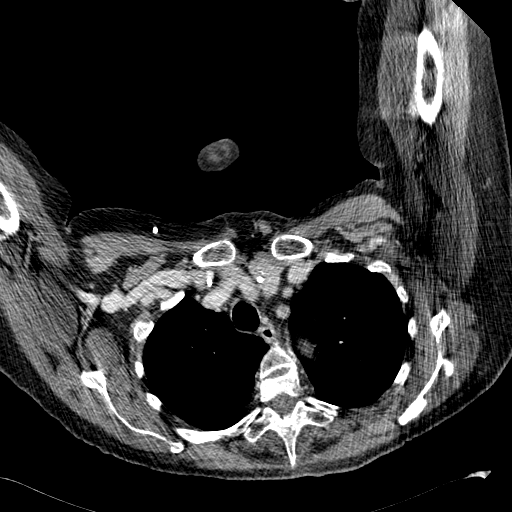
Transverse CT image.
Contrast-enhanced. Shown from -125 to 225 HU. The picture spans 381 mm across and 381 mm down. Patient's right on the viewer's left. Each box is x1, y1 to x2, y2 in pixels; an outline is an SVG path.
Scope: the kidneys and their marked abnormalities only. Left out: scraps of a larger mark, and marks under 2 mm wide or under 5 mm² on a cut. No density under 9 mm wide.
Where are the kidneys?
No kidney is on this slice, which lies about 18 cm above the level of the kidneys.
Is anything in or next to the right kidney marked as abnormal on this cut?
No.
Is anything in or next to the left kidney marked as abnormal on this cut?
No.